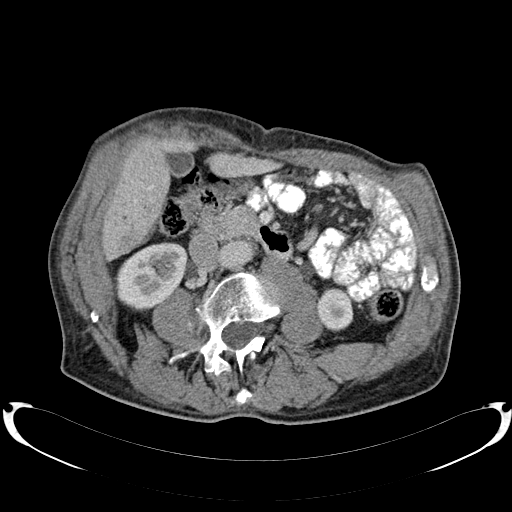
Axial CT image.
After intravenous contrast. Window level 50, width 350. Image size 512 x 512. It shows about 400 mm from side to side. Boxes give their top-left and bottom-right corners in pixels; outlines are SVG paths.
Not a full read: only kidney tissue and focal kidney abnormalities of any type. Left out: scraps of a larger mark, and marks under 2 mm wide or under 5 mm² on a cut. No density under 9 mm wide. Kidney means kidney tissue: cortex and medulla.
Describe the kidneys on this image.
Right kidney tissue: x1=114 y1=241 x2=189 y2=312, at the level of its lower third. The left renal parenchyma is at x1=317 y1=287 x2=354 y2=332, at the level of its lower third.
No focal abnormality is marked in either kidney on this image.